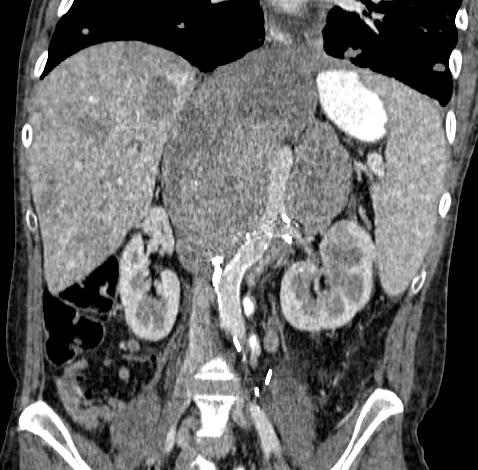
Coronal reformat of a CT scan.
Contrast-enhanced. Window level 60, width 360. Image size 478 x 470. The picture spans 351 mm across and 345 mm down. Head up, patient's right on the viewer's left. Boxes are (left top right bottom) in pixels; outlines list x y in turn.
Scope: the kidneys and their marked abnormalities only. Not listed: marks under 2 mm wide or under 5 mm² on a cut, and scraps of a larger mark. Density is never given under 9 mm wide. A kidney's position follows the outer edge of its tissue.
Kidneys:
Right kidney tissue: in two parts, outline (138 236 141 237 143 243 143 250 148 261 149 267 147 271 150 278 154 282 159 282 161 280 161 272 167 270 169 272 173 272 179 280 179 310 174 320 175 323 166 337 162 339 144 339 142 337 135 335 125 317 126 312 123 306 124 303 121 292 122 271 120 266 122 264 120 260 124 256 124 251 131 244 133 239) and outline (153 208 163 208 166 212 169 228 174 237 173 240 174 247 172 249 173 251 167 251 161 245 160 241 157 241 151 235 149 235 143 230 142 225 145 221 144 219 149 215). The left renal parenchyma is at (279 221 375 333).
No focal abnormality is marked in either kidney on this image.